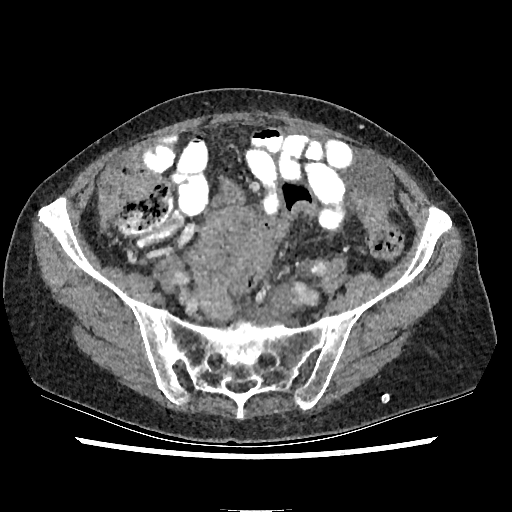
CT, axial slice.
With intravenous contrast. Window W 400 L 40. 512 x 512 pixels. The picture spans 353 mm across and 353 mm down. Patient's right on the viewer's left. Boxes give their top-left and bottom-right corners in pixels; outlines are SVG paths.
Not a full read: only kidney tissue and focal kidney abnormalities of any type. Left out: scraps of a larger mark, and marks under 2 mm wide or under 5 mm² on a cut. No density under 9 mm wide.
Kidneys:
No kidney is on this slice, which lies roughly 7 cm below the level of the kidneys.